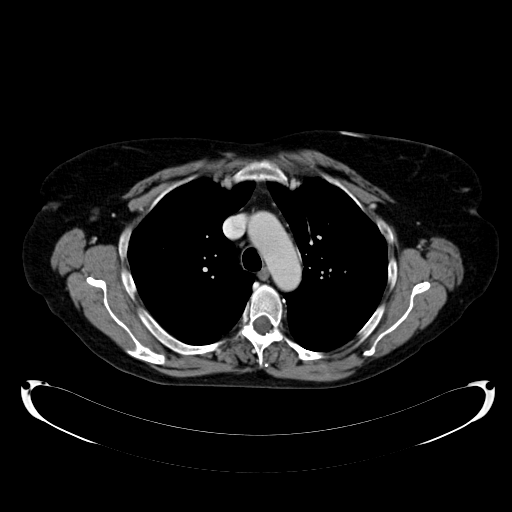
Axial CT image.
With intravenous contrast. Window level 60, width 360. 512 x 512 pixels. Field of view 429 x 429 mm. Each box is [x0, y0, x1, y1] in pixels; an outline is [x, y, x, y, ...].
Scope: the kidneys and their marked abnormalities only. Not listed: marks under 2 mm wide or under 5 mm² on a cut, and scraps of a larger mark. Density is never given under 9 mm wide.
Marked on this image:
This slice is roughly 18 cm above the level of the kidney and shows no kidney.